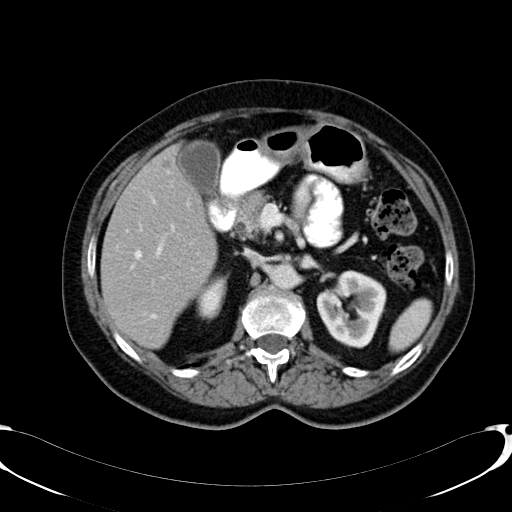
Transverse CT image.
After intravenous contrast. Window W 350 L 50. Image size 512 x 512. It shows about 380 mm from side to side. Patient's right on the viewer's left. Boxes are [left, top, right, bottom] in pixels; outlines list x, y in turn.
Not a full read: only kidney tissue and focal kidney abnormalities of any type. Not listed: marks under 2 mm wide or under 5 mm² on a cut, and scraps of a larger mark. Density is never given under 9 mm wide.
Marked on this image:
Right kidney tissue: [195, 274, 228, 319], cut through its upper pole. Left kidney [315, 269, 387, 350], at the level of its interpolar region.
No abnormality is recorded in either kidney on this cut.